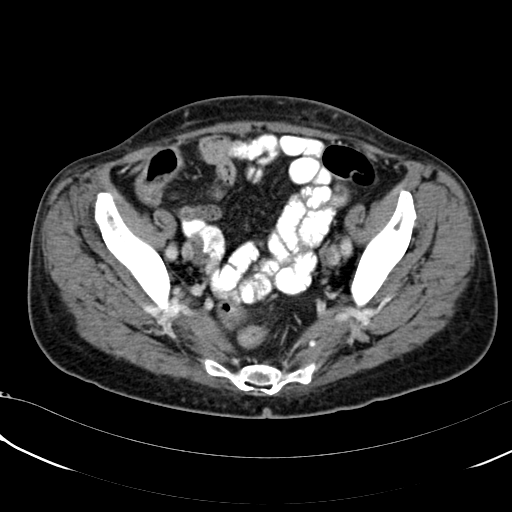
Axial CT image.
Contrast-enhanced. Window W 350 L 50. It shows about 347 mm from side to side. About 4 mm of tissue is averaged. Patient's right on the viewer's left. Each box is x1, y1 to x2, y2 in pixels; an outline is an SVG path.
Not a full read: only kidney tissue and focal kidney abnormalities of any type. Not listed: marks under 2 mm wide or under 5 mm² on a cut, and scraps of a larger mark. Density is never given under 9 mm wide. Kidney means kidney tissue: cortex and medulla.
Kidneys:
No kidney is on this slice, which lies roughly 9 cm below the level of the kidneys.